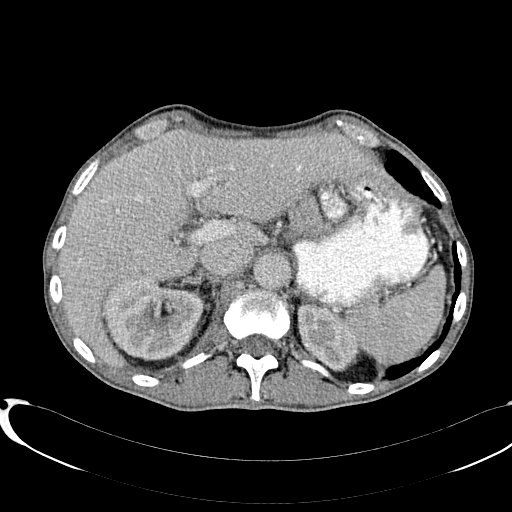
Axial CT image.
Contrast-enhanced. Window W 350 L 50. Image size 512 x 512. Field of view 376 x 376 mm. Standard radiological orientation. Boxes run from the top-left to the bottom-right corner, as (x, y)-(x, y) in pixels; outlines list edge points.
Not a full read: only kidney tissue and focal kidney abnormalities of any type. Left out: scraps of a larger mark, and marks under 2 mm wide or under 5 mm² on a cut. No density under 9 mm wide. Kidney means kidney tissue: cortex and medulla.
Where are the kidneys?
Right kidney tissue: outline (140, 276) (153, 279) (161, 289) (161, 295) (157, 300) (155, 310) (152, 309) (148, 315) (144, 316) (150, 317) (152, 323) (153, 323) (154, 321) (162, 321) (170, 314) (169, 310) (165, 307) (165, 290) (188, 291) (189, 293) (196, 294) (202, 301) (202, 317) (200, 318) (199, 323) (196, 326) (195, 332) (193, 333) (191, 340) (176, 355) (173, 355) (172, 357) (168, 357) (162, 360) (144, 360) (145, 359) (141, 357) (133, 357) (132, 355) (129, 355) (127, 351) (124, 350) (117, 342) (114, 338) (112, 329) (110, 328) (109, 318) (105, 313) (106, 300) (108, 299) (110, 293) (112, 292) (114, 287) (120, 285) (121, 283) (132, 281) (133, 279) (138, 279). Left kidney tissue: outline (303, 304) (315, 305) (329, 310) (331, 314) (340, 319) (344, 323) (357, 341) (359, 352) (356, 357) (345, 368) (336, 370) (325, 365) (305, 347) (299, 331) (298, 318) (298, 311), at the level of its upper pole.
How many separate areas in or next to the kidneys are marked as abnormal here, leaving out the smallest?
None.
No focal abnormality is marked in either kidney on this image.